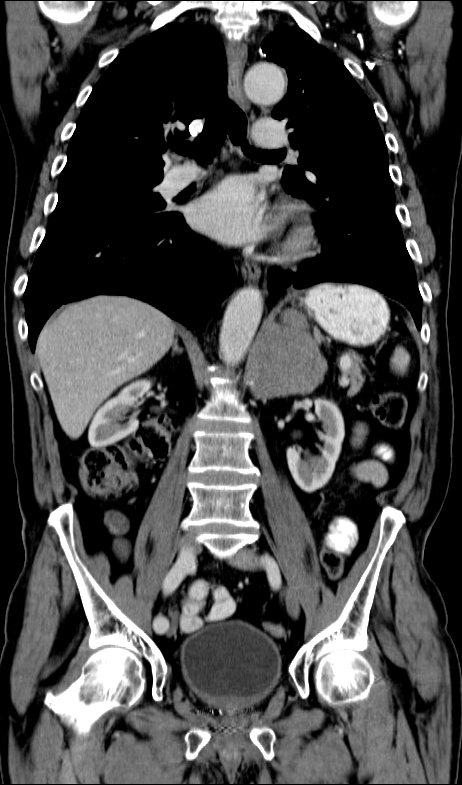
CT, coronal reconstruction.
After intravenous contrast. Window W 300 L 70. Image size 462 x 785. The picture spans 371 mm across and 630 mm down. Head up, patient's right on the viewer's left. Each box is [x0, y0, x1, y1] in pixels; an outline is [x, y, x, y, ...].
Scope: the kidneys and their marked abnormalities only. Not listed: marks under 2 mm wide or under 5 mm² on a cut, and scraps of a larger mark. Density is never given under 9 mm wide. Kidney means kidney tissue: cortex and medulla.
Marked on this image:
Right kidney tissue: [86, 380, 152, 449]. The left renal parenchyma is at [285, 397, 347, 493].
No focal abnormality is marked in either kidney on this image.